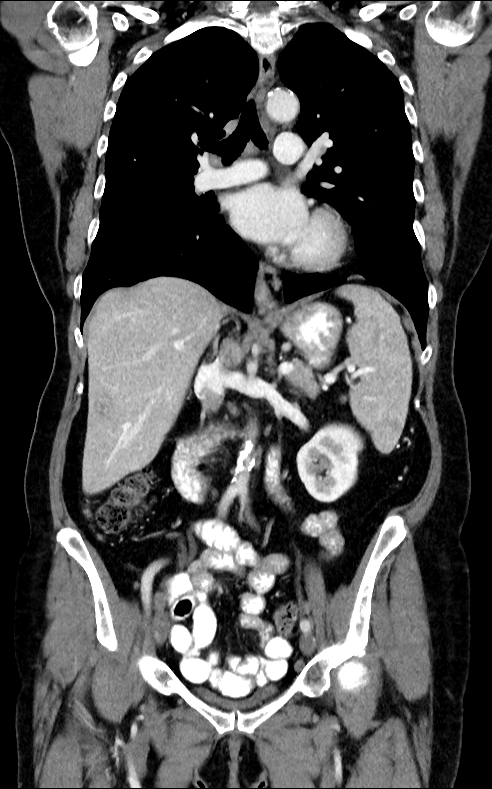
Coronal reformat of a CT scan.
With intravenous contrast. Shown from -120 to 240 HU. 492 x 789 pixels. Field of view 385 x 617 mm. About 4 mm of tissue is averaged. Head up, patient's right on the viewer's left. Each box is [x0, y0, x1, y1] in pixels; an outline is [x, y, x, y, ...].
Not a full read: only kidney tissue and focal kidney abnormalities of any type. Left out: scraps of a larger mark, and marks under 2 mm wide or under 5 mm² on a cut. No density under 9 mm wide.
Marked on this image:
No right kidney on this image. Left kidney tissue: [295, 423, 363, 504].
No focal abnormality is marked in the left kidney on this image.